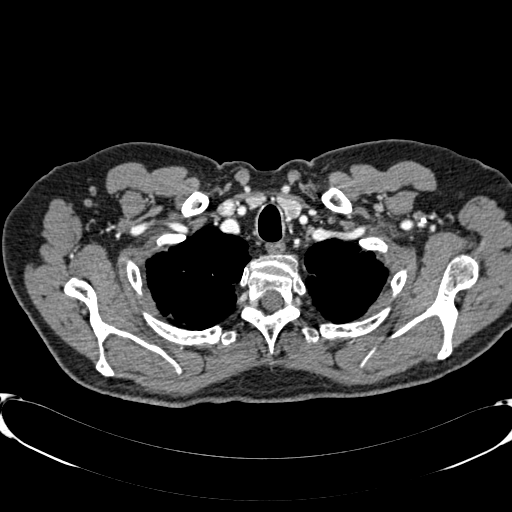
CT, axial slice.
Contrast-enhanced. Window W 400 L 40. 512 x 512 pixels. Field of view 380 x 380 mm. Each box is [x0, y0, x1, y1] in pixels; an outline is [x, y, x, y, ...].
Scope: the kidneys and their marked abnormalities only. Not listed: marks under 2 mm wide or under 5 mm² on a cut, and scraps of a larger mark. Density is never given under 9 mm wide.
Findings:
This slice is about 28 cm above the level of the kidneys and shows no kidney.